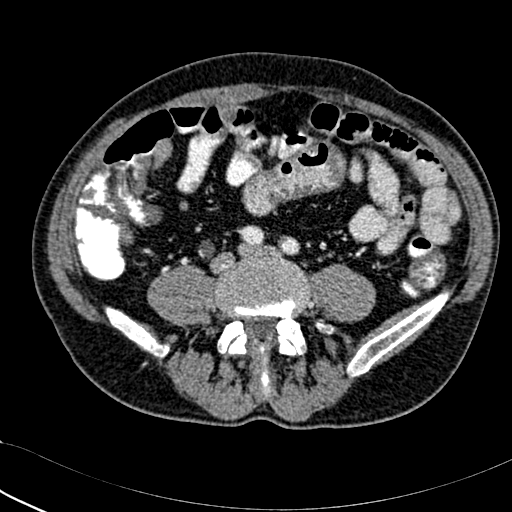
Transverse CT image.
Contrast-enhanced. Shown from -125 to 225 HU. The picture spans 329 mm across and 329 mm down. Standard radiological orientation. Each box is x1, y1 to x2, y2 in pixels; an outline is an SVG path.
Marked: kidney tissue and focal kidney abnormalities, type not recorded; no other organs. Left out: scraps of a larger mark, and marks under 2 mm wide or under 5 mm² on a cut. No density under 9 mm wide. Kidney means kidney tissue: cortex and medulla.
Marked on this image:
No kidney is on this slice, which lies about 3 cm below the level of the kidney.